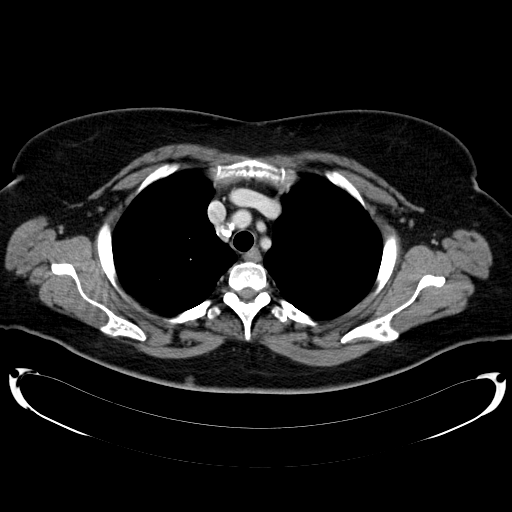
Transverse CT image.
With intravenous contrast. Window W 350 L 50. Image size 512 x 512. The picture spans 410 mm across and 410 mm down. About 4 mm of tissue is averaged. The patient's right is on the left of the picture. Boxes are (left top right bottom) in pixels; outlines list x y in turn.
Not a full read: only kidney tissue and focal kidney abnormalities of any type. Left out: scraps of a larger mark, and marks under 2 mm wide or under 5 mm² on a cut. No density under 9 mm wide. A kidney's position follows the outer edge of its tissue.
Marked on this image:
The slice lies above the level of the kidney, by about 28 cm; no kidney tissue is cut.